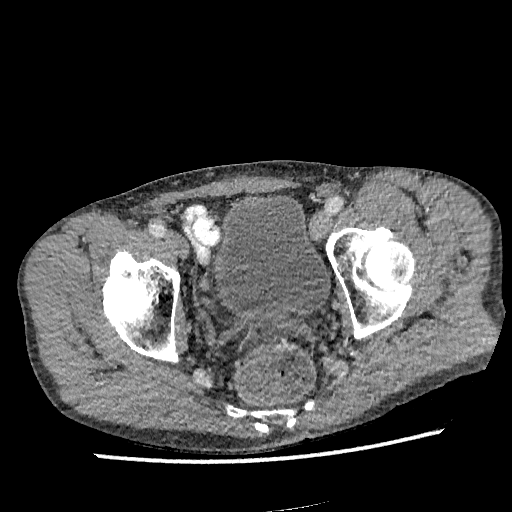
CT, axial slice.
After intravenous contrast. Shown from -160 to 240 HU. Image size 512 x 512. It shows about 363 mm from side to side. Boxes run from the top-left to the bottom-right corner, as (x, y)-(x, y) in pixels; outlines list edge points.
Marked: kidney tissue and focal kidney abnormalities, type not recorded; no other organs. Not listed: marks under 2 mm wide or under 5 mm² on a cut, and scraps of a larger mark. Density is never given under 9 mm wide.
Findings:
This slice is roughly 13 cm below the level of the kidneys and shows no kidney.